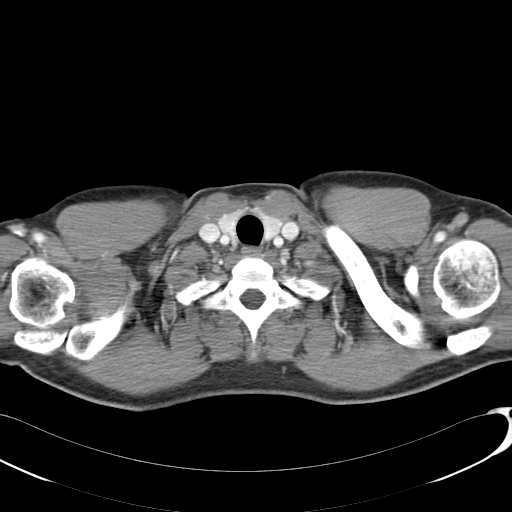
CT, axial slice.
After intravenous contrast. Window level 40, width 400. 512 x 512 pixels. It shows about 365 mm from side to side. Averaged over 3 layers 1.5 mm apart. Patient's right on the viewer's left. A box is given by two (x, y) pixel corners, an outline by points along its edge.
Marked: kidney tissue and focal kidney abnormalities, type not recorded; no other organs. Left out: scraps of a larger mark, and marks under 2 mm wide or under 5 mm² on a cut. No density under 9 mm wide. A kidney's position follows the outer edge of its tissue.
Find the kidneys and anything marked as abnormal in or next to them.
No kidney is on this slice, which lies roughly 29 cm above the level of the kidneys.